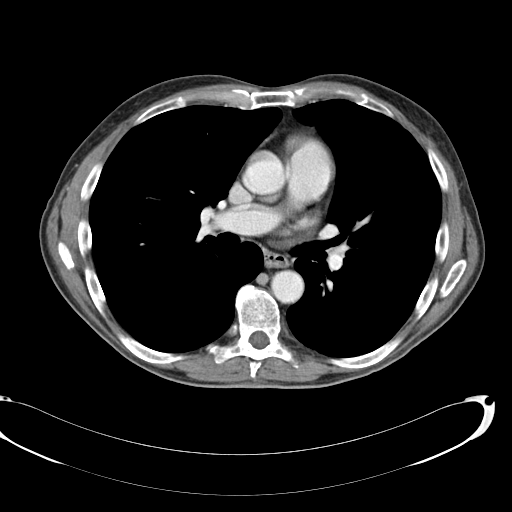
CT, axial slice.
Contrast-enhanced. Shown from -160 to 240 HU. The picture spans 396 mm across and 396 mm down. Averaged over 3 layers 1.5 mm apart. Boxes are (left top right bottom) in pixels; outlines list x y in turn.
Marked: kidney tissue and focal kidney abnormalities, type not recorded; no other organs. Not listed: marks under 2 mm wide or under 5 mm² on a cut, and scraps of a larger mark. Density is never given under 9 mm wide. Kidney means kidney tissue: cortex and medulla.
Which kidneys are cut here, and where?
This slice is about 13 cm above the level of the kidney and shows no kidney.
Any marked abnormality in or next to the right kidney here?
No.
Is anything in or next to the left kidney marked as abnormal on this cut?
No.